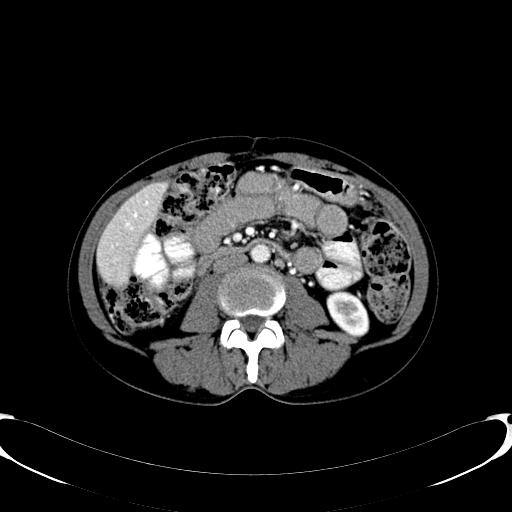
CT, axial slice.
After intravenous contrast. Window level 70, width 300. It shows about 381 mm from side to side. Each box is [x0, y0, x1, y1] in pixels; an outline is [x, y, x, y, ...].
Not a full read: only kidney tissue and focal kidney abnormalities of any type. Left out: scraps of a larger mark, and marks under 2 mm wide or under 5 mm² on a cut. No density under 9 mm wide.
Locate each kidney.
No right kidney on this image. Left kidney tissue: outline [339, 292, 349, 293, 359, 298, 361, 303, 366, 308, 368, 322, 370, 323, 370, 327, 368, 328, 366, 335, 361, 337, 351, 336, 343, 331, 333, 321, 331, 314, 329, 313, 327, 301, 328, 297, 331, 294], cut through its lower third.
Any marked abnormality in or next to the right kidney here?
No.
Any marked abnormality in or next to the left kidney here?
No. No focal abnormality is marked in the left kidney on this image.